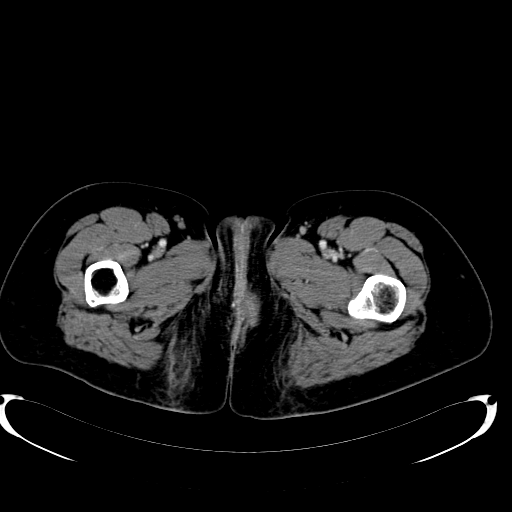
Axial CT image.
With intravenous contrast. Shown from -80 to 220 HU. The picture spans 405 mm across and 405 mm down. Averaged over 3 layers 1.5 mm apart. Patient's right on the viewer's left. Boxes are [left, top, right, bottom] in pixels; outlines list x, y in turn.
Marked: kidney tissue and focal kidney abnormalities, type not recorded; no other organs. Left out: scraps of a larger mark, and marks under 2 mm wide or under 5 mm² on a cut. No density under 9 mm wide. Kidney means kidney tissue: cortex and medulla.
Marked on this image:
The slice lies below the level of the kidney, by roughly 25 cm; no kidney tissue is cut.